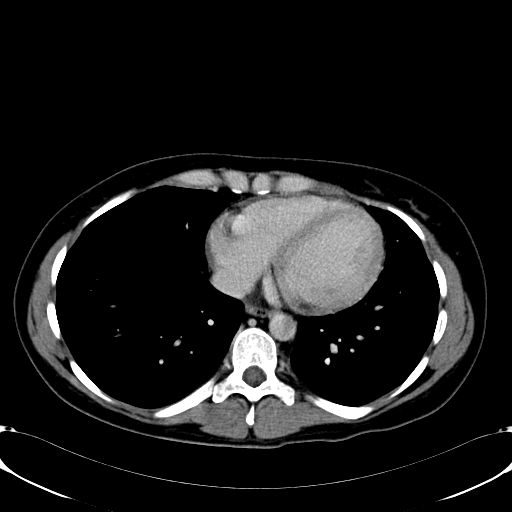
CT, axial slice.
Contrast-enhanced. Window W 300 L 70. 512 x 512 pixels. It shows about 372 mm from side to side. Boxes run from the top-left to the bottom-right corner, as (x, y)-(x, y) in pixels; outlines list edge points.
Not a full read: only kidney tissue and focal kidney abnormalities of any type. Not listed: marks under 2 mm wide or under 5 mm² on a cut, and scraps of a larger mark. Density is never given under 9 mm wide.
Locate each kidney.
The slice lies above the level of the kidneys, by roughly 5 cm; no kidney tissue is cut.
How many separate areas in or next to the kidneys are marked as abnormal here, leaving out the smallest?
None.